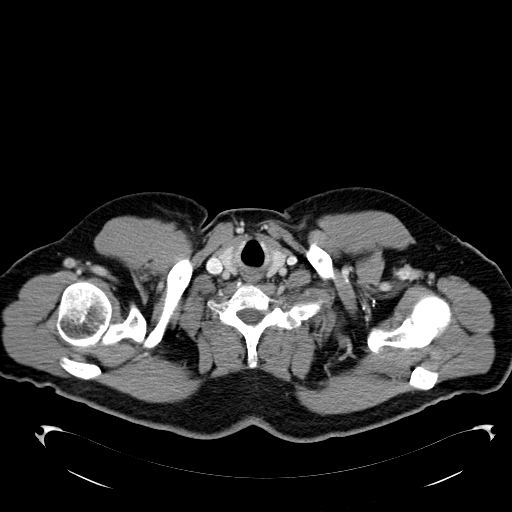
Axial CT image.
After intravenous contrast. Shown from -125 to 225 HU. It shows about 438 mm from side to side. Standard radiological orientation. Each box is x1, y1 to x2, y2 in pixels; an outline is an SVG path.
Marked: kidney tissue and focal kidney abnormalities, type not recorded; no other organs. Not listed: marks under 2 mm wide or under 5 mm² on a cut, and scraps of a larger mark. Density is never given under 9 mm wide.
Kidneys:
This slice is about 29 cm above the level of the kidneys and shows no kidney.